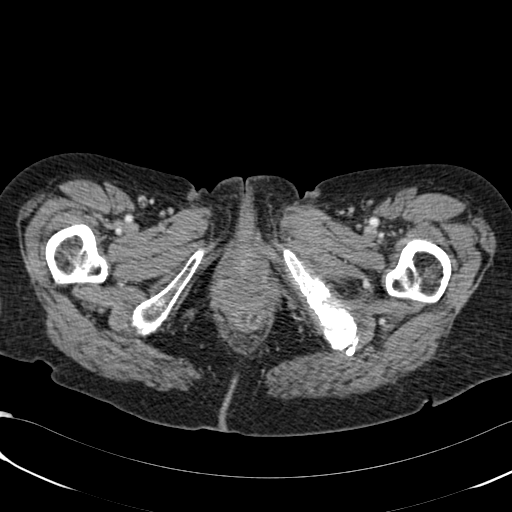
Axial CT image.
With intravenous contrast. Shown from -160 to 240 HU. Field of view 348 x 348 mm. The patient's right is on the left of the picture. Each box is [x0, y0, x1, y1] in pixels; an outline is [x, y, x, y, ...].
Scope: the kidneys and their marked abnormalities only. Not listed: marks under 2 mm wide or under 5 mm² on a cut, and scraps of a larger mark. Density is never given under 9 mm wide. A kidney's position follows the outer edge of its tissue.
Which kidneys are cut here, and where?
No kidney is on this slice, which lies roughly 21 cm below the level of the kidneys.
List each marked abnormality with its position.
None.